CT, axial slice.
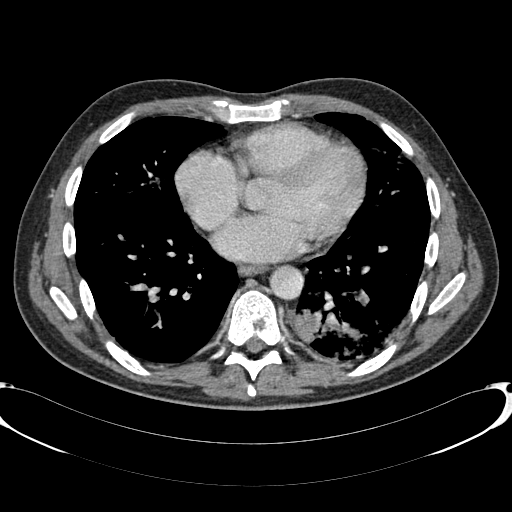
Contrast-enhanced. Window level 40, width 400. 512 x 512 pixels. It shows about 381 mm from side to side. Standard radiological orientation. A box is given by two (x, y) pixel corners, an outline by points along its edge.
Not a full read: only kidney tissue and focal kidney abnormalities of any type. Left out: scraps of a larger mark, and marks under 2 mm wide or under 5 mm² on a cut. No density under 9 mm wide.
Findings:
The slice lies above the level of the kidneys, by about 9 cm; no kidney tissue is cut.